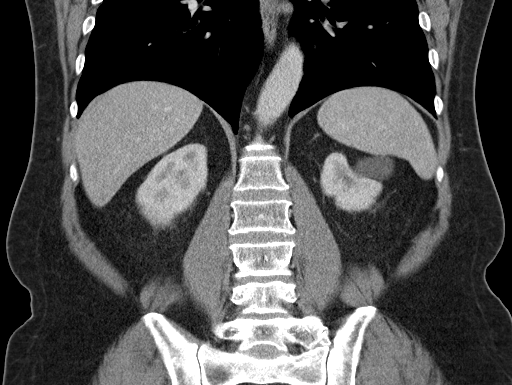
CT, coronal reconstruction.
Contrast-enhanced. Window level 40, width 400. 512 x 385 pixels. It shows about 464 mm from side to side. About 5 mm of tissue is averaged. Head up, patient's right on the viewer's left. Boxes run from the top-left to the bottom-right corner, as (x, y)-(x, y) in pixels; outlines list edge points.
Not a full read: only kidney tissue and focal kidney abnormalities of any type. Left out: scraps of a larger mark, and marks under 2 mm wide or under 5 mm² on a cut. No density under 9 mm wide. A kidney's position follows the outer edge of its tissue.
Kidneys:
Right kidney tissue: (135, 142)-(210, 227). Left kidney tissue: outline (334, 152) (342, 153) (346, 157) (350, 167) (358, 175) (381, 182) (381, 193) (377, 201) (370, 208) (356, 212) (348, 212) (337, 206) (332, 199) (325, 193) (321, 185) (320, 175) (326, 158).
| Finding and side | Description | Size on this cut | Attenuation | Position |
|---|---|---|---|---|
| focal lesion, left kidney | lateral part | 35 by 23 mm | mean about 5 HU, close to water in density, hypodense to the adjacent parenchyma (100 HU) | (353, 153)-(393, 180) |
The right kidney shows no marked focal lesion here.